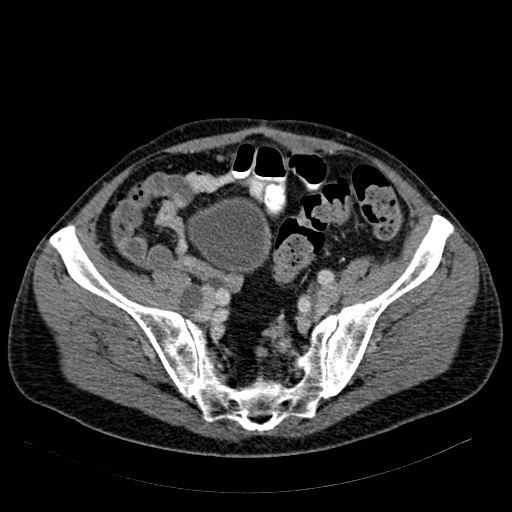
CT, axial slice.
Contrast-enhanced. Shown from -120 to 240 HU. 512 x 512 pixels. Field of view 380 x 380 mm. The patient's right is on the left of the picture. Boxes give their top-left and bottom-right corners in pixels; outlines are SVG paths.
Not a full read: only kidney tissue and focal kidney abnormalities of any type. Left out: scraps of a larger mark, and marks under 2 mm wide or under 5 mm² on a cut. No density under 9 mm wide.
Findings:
This slice is about 8 cm below the level of the kidneys and shows no kidney.